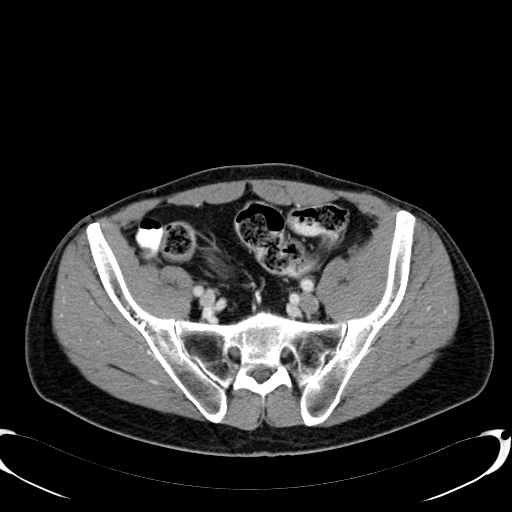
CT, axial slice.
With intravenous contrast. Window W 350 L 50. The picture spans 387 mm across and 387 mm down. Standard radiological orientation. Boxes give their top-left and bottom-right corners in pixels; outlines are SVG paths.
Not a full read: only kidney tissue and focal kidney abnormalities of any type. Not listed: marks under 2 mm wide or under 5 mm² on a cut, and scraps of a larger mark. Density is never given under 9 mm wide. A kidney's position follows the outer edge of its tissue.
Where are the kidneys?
This slice is about 14 cm below the level of the kidney and shows no kidney.
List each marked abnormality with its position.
None.